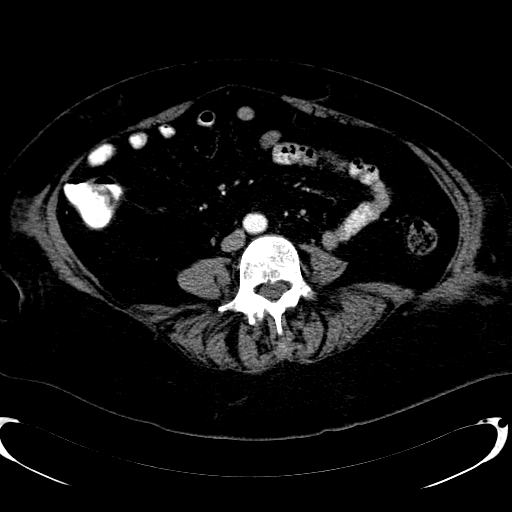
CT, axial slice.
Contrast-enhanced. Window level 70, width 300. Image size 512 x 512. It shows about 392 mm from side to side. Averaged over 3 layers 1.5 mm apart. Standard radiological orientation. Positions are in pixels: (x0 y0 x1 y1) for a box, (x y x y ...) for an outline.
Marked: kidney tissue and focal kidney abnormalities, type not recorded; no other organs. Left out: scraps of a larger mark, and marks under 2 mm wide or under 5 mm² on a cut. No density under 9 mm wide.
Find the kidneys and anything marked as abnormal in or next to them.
No kidney is on this slice, which lies less than 3 cm below the level of the kidneys.